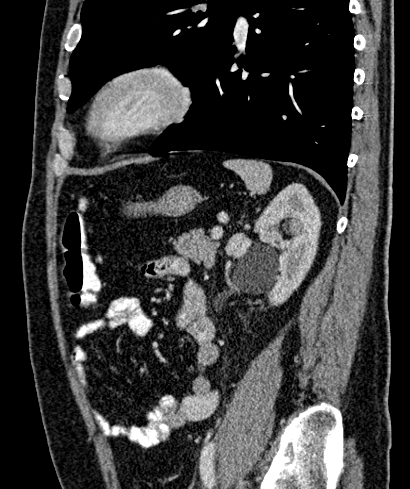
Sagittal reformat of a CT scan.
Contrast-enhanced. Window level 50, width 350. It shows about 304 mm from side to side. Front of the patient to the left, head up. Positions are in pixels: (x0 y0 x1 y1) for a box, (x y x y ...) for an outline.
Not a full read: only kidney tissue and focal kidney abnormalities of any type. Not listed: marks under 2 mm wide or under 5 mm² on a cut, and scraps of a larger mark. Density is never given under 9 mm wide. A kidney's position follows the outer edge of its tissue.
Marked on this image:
Left kidney tissue: (254 181 324 309).
No abnormality is recorded in the left kidney on this cut.